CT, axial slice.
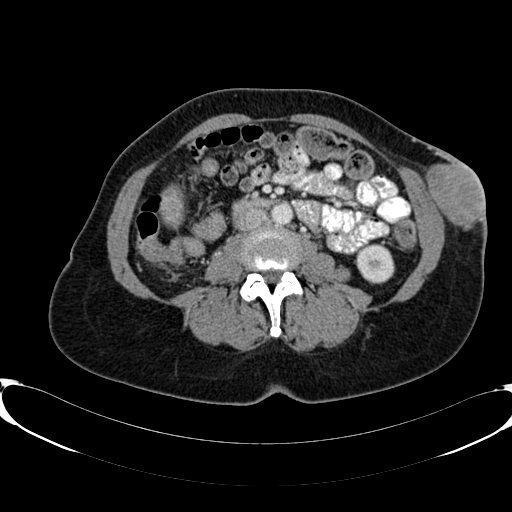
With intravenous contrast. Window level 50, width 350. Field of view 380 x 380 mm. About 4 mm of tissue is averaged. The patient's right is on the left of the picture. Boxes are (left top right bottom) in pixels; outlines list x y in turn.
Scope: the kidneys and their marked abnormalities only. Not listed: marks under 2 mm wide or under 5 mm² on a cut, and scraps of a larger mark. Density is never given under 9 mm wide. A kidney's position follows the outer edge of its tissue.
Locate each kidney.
The right kidney ends at about this level. Left kidney (355 242 397 285), at the level of its lower pole.
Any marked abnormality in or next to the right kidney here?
No.
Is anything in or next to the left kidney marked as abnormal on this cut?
No. The left kidney shows no marked abnormality here.